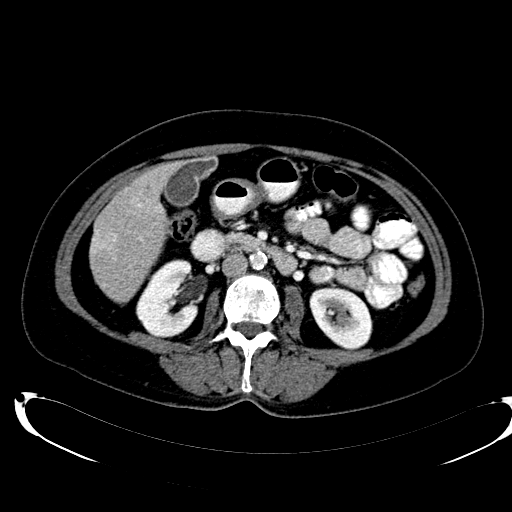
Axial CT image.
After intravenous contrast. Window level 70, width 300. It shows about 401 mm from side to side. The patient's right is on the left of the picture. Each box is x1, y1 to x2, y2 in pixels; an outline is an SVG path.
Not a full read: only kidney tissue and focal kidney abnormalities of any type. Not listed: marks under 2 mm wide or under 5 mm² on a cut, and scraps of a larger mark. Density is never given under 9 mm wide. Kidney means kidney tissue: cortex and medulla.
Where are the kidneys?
Right kidney x1=135 y1=259 x2=200 y2=339, at the level of its mid portion. Left kidney x1=308 y1=287 x2=373 y2=349.
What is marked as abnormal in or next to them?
No focal abnormality is marked in either kidney on this image.